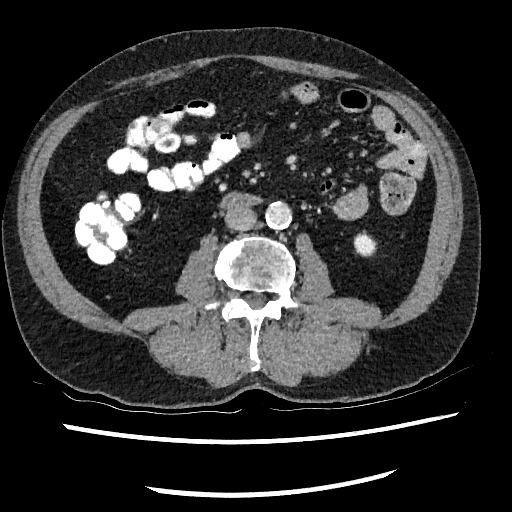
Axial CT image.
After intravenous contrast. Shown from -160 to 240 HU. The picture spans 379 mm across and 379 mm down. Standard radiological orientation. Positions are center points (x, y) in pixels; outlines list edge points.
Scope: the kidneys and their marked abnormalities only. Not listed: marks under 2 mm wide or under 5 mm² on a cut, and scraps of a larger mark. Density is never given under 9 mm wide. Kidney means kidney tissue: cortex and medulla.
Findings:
No right kidney on this image. Left kidney tissue: outline (359, 234) (369, 235) (376, 242) (376, 251) (370, 257) (366, 257) (365, 255) (359, 254) (357, 250) (355, 249) (354, 239) (355, 236); the slice crosses its lower pole.
No focal abnormality is marked in the left kidney on this image.